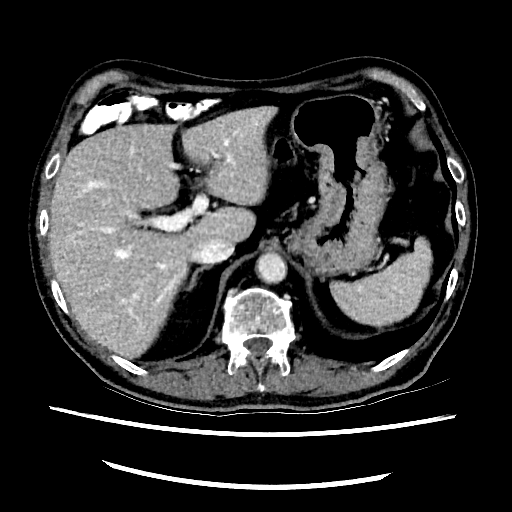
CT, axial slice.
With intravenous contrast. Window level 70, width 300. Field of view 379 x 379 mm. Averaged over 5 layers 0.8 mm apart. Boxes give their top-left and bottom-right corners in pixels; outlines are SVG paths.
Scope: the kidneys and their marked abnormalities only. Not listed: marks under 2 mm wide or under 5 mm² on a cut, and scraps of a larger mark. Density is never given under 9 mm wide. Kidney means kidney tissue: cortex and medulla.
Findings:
The slice lies above the level of the kidneys, by less than 3 cm; no kidney tissue is cut.